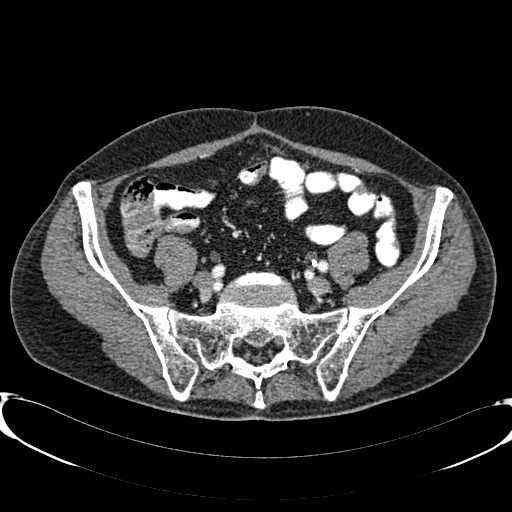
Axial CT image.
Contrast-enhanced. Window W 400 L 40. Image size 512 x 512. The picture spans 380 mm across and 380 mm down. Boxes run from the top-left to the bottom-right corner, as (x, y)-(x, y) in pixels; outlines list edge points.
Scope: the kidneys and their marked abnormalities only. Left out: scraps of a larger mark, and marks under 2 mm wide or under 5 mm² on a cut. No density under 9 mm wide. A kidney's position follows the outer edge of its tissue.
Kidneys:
This slice is about 10 cm below the level of the kidneys and shows no kidney.